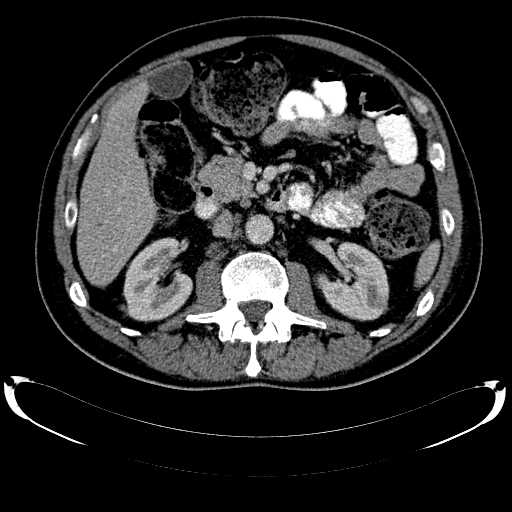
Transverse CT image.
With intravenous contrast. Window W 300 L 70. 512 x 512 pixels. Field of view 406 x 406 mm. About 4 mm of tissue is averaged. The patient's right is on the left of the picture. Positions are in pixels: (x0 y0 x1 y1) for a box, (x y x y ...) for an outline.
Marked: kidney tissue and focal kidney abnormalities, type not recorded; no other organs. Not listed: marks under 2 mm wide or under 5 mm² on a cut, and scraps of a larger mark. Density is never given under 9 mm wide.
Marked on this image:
Right kidney tissue: (122 236 195 324), at the level of its interpolar region. Left kidney (314 240 391 322); the slice crosses its interpolar region.
The left kidney shows no marked lesion here.